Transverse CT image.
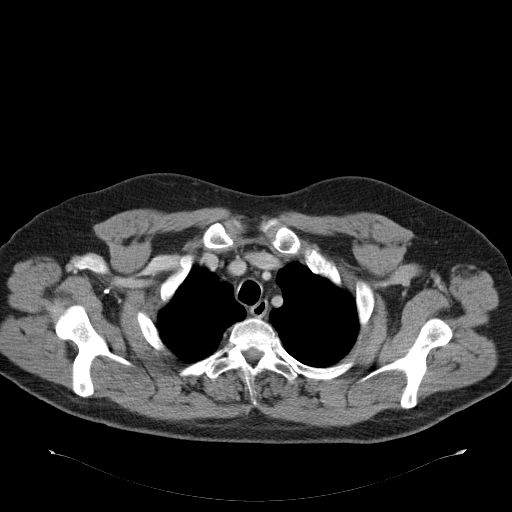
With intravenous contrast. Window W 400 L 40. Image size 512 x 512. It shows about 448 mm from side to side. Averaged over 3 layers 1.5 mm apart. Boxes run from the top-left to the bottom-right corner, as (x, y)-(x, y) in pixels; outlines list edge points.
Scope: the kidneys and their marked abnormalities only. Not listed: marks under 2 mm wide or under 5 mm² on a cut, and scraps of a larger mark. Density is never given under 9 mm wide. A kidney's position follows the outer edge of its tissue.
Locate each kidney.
The slice lies above the level of the kidneys, by roughly 26 cm; no kidney tissue is cut.
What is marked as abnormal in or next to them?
None.